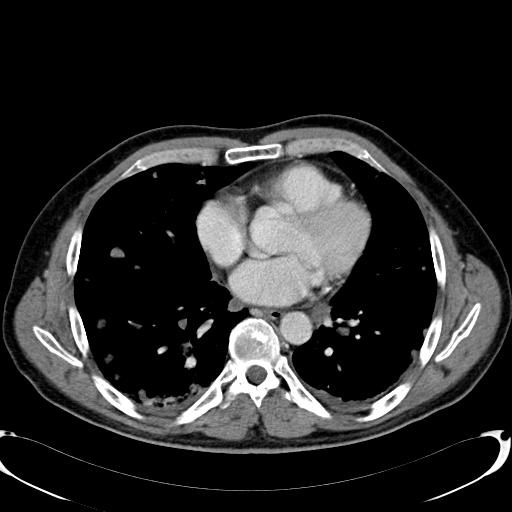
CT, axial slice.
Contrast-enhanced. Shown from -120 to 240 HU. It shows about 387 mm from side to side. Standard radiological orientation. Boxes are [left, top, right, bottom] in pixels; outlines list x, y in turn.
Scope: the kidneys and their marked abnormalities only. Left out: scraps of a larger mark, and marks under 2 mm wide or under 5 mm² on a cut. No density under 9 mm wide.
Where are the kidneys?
No kidney is on this slice, which lies about 10 cm above the level of the kidney.
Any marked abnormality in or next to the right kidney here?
No.
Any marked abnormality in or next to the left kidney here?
No.